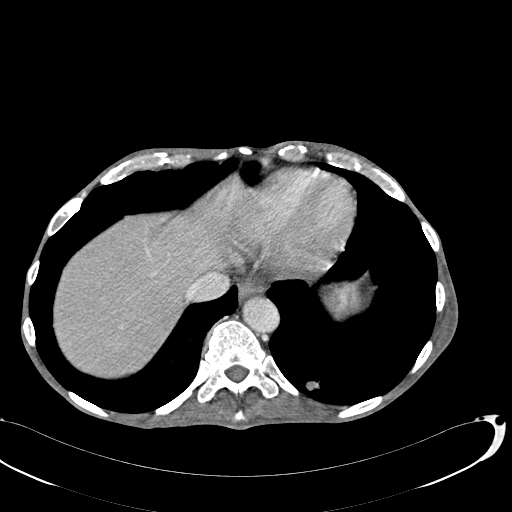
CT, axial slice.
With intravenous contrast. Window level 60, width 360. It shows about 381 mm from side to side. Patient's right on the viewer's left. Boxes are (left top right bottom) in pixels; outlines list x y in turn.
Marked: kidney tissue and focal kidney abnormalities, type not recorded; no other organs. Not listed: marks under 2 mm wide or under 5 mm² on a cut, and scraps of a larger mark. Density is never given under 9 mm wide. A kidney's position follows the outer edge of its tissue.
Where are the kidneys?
The slice lies above the level of the kidney, by about 9 cm; no kidney tissue is cut.
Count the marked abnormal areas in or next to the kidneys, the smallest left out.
None.